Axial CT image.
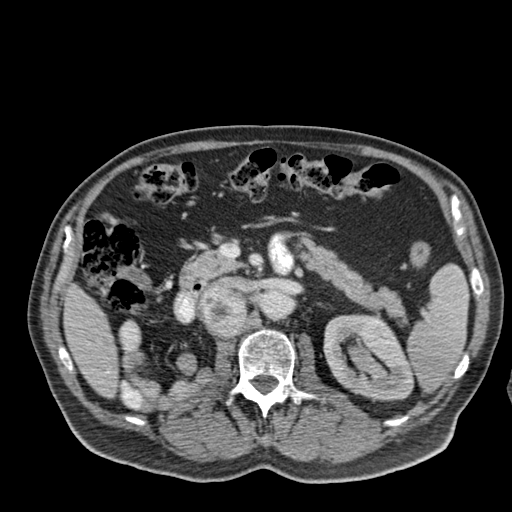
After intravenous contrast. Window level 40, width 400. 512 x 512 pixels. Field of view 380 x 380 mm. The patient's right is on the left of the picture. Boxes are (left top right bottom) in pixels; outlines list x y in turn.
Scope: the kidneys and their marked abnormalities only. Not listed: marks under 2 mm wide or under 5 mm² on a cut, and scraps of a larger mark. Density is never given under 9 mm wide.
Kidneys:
Right kidney tissue: outline (215 286 231 291 241 298 246 304 246 324 235 335 220 335 211 330 202 319 202 298 210 288); the outlined structure lies near the midline and may not be kidney. Left kidney tissue: outline (341 315 366 315 376 317 380 318 382 321 384 321 391 327 397 341 399 342 400 347 403 350 404 355 407 358 408 364 410 365 412 372 414 373 414 388 406 399 376 400 372 399 371 397 360 395 359 393 350 391 349 389 344 387 333 375 333 372 331 371 330 366 327 364 326 360 325 331 327 323 331 319 335 317 340 317).
No focal lesion is recorded in either kidney on this cut.